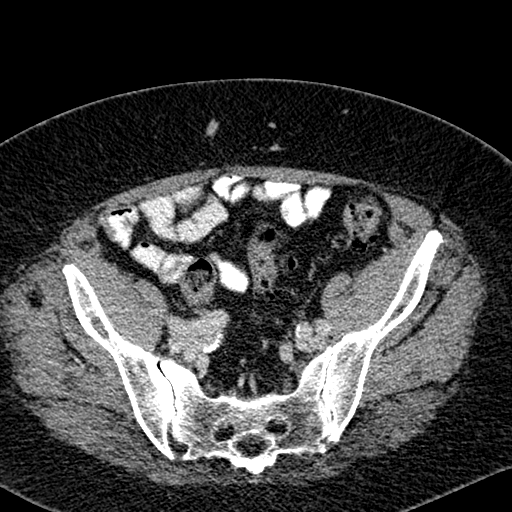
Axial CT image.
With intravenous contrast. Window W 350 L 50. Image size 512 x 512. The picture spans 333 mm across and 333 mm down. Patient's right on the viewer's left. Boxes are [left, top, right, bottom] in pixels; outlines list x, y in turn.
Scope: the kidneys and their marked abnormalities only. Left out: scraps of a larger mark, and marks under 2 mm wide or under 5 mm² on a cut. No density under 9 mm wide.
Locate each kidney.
The slice lies below the level of the kidneys, by about 9 cm; no kidney tissue is cut.
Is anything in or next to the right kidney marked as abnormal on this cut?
No.
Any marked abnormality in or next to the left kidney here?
No.